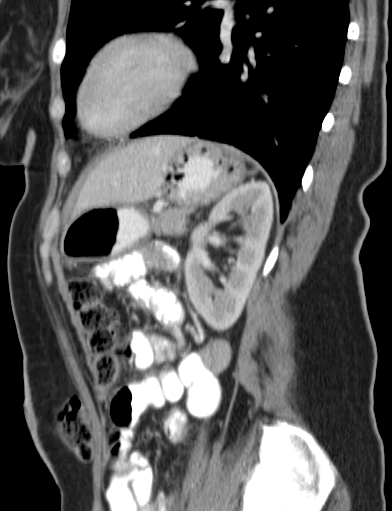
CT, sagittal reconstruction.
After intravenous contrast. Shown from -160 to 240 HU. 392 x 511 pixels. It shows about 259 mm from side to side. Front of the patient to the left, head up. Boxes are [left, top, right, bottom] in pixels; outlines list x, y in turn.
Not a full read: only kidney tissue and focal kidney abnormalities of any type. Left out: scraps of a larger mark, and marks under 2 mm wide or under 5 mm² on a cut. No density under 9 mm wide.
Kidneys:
Left kidney tissue: [183, 180, 275, 333].
The left kidney shows no marked focal abnormality here.